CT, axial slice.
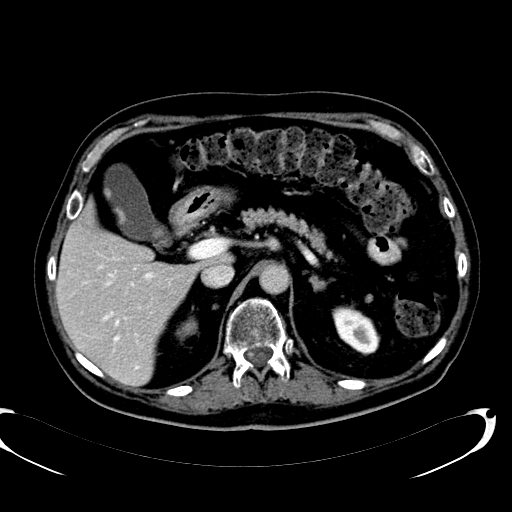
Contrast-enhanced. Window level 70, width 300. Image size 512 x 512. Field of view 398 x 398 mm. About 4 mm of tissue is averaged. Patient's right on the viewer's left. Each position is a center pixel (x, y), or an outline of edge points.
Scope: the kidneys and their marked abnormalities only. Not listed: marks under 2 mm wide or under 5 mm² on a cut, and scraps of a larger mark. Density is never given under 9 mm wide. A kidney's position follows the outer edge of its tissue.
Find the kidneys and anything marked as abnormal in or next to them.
Right kidney tissue: center (190, 327). Left kidney tissue: outline (340, 307) (356, 310) (372, 321) (379, 337) (379, 346) (376, 352) (369, 355) (364, 355) (353, 349) (339, 337) (332, 314) (334, 310); the slice crosses its upper third.
No lesion is recorded in either kidney on this cut.